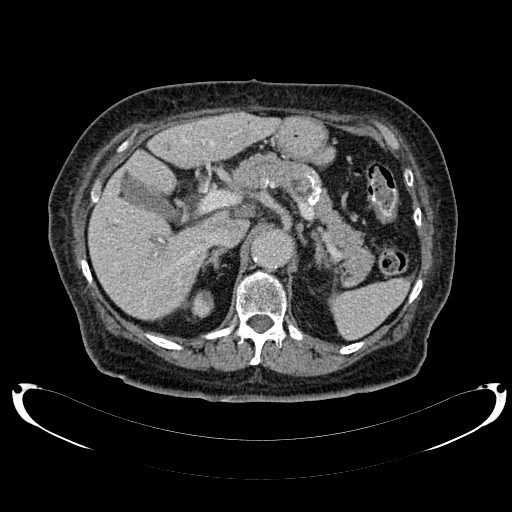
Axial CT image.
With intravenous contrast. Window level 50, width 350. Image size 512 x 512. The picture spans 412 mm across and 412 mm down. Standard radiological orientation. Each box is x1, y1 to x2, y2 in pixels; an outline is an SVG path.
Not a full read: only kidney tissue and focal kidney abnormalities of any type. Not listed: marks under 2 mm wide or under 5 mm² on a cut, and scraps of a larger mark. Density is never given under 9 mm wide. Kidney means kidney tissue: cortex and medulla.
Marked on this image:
Right kidney tissue: outline M198 292H201L202 298L205 301H208L214 298L215 302L214 308L211 310L208 316L203 318L194 317L193 314L190 312V308L194 304L191 299Z; the slice crosses its upper pole. This cut lies at the very end of the left kidney.
| Finding and side | Description | Size on this cut | Attenuation | Position |
|---|---|---|---|---|
| abnormality, right kidney | lateral part | 12 mm | - | x1=178 y1=299 x2=195 y2=310 |
| abnormality, right kidney | anterior part | 10 mm | - | x1=200 y1=288 x2=214 y2=302 |